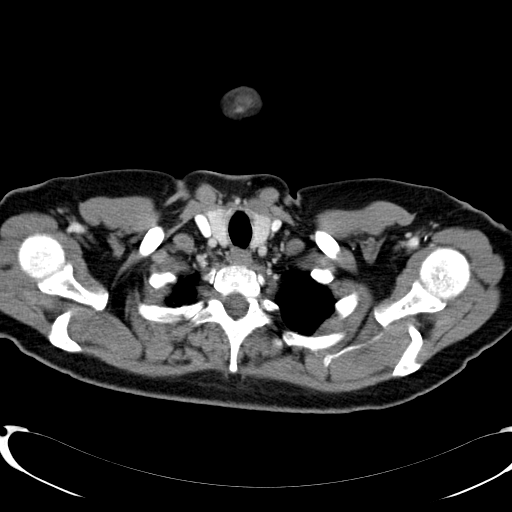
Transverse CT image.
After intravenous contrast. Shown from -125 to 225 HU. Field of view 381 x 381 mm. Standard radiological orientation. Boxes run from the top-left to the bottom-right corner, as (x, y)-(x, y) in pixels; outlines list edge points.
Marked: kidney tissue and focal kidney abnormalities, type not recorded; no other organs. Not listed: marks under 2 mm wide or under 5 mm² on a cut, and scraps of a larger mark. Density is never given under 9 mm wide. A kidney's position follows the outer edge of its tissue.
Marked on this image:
The slice lies above the level of the kidneys, by roughly 25 cm; no kidney tissue is cut.